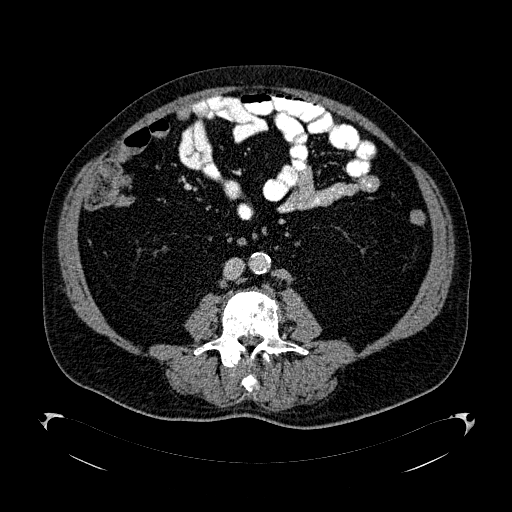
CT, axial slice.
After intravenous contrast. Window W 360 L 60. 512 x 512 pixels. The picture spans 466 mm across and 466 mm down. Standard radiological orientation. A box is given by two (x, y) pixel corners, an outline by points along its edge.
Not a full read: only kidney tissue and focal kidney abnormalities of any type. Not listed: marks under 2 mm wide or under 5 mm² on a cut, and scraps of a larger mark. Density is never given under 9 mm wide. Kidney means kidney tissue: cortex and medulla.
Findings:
This slice is less than 3 cm below the level of the kidneys and shows no kidney.